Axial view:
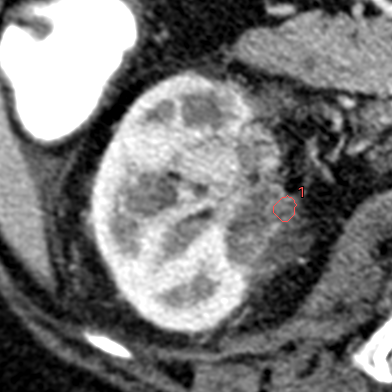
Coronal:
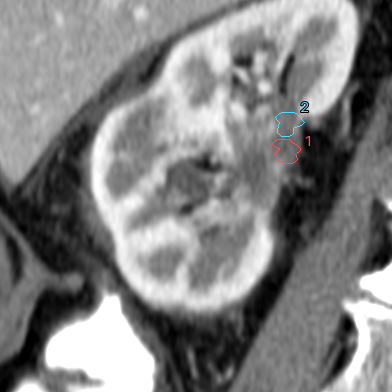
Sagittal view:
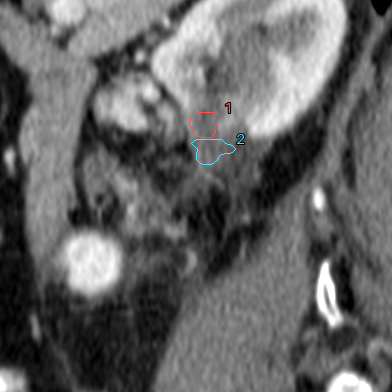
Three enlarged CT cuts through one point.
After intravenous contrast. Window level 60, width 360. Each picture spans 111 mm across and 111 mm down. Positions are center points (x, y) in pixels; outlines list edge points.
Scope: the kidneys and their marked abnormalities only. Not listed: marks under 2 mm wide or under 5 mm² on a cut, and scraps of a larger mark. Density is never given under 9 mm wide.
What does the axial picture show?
Right kidney tissue: outline (186, 75) (200, 75) (209, 80) (235, 85) (243, 96) (259, 96) (266, 92) (277, 92) (284, 97) (286, 101) (284, 115) (276, 120) (257, 120) (247, 128) (243, 142) (249, 148) (279, 148) (277, 168) (261, 171) (260, 175) (255, 177) (271, 178) (279, 185) (286, 199) (283, 199) (275, 207) (275, 212) (283, 220) (287, 220) (297, 211) (303, 227) (302, 257) (298, 254) (285, 267) (276, 269) (251, 290) (248, 290) (223, 318) (220, 318) (213, 325) (199, 330) (175, 330) (171, 327) (165, 327) (145, 316) (130, 301) (127, 293) (100, 255) (97, 240) (93, 234) (93, 218) (90, 214) (93, 188) (97, 184) (97, 175) (111, 149) (116, 130) (123, 118) (154, 87) (172, 78) (182, 78); the slice crosses its middle third.
1. 6 x 5 mm focal abnormality of the right kidney, medial part.
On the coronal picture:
Right kidney tissue: outline (266, 0) (348, 0) (356, 7) (359, 11) (359, 22) (346, 87) (322, 119) (303, 125) (303, 145) (301, 147) (296, 147) (288, 141) (280, 141) (275, 144) (282, 148) (277, 155) (278, 156) (281, 160) (290, 163) (290, 168) (288, 176) (282, 181) (270, 206) (267, 217) (275, 246) (261, 278) (231, 311) (207, 317) (184, 317) (145, 303) (130, 288) (122, 271) (109, 223) (93, 193) (89, 173) (93, 142) (111, 110) (135, 94) (153, 88) (158, 84) (165, 68) (166, 58) (177, 43) (238, 10).
1. 8 x 6 mm focal abnormality of the right kidney, medial middle third.
2. 7 x 6 mm focal abnormality of the right kidney, medial middle third.
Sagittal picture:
Right kidney tissue: in three parts, outline (87, 230) (101, 230) (108, 234) (114, 241) (119, 253) (119, 276) (102, 294) (79, 292) (71, 277) (66, 261) (66, 244) (73, 237), center (100, 172) and outline (200, 0) (342, 0) (347, 10) (343, 44) (326, 86) (310, 106) (295, 118) (295, 122) (287, 127) (271, 144) (261, 158) (259, 166) (248, 177) (211, 176) (210, 171) (205, 165) (213, 162) (221, 152) (233, 149) (221, 142) (212, 142) (209, 138) (214, 133) (213, 126) (220, 117) (193, 114) (171, 95) (152, 66) (151, 59) (154, 49) (167, 39) (183, 16) (partly outside the picture).
1. 9 x 7 mm focal abnormality of the right kidney, anterior middle third.
2. Focal abnormality of the right kidney, middle third, 12 x 7 mm.
Axial center (285, 208), coronal center (286, 151) and sagittal center (213, 152) show the same focal abnormality: right kidney, medial middle third, transverse 7 mm, AP 12 mm, craniocaudal 6 mm.